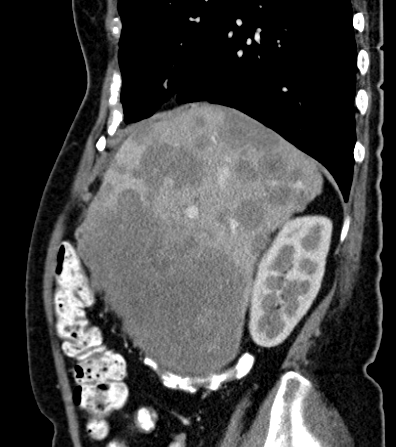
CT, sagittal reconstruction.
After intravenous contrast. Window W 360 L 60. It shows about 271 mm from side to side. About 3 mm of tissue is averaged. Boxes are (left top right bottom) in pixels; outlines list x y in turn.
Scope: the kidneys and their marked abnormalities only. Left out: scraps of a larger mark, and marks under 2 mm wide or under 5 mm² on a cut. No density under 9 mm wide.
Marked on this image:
Right kidney tissue: (249 213 335 349).
No focal abnormality is marked in the right kidney on this image.